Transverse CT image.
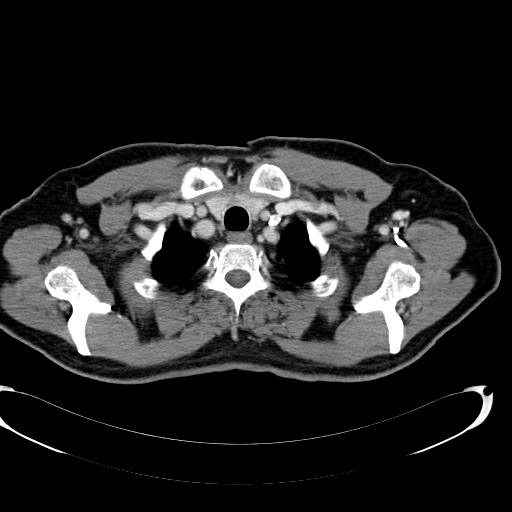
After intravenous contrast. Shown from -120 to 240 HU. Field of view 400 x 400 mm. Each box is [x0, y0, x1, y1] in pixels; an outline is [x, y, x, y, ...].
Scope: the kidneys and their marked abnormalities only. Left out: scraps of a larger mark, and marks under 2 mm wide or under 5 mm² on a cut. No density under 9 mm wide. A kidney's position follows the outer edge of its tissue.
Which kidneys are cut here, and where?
The slice lies above the level of the kidney, by roughly 28 cm; no kidney tissue is cut.
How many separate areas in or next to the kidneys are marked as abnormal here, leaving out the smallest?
None.